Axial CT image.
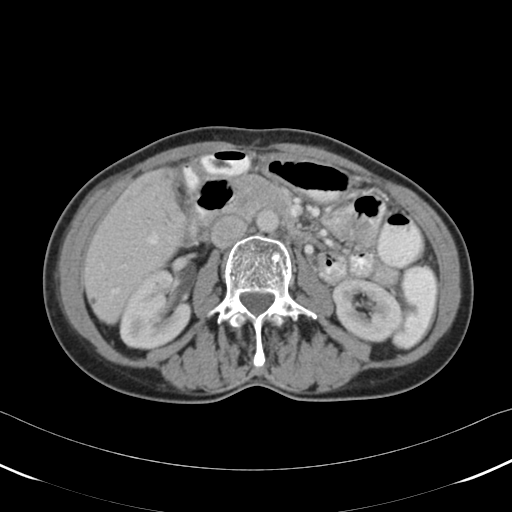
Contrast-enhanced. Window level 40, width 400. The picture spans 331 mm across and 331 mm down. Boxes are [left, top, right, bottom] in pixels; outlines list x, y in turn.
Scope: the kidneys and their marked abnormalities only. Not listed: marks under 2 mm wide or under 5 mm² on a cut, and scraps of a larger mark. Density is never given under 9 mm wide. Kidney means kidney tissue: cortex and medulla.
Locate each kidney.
Right kidney [119, 269, 192, 350], at the level of its interpolar region. The left renal parenchyma is at [332, 278, 404, 344], cut through its lower pole.
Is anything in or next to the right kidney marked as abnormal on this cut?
None to list on this cut.
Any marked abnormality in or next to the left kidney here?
No. The left kidney shows no marked focal lesion here.